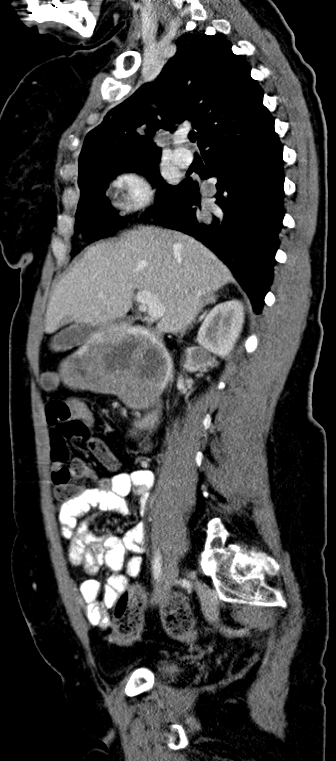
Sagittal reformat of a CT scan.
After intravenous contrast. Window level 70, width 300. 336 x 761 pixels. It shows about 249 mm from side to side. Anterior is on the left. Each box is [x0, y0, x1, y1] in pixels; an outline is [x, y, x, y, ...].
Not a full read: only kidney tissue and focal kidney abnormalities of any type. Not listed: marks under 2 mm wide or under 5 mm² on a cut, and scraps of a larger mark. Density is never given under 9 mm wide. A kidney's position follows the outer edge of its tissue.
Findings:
Right kidney tissue: outline [232, 300, 241, 302, 244, 306, 244, 318, 239, 328, 241, 332, 237, 343, 231, 349, 211, 363, 194, 362, 192, 359, 193, 352, 200, 346, 198, 345, 198, 333, 206, 315, 220, 303].
No focal abnormality is marked in the right kidney on this image.